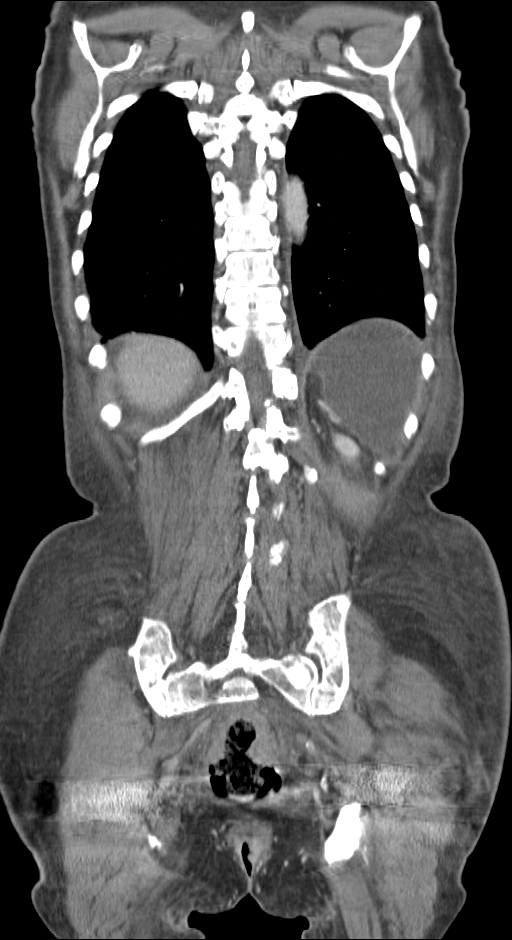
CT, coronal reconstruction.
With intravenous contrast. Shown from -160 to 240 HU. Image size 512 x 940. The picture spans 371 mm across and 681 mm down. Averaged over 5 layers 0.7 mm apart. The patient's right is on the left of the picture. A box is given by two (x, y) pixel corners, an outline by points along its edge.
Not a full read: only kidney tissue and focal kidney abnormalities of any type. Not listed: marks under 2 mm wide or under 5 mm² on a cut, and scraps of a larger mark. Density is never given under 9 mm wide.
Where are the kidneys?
The right kidney is not seen on this cut. Left kidney tissue: (332, 434)-(360, 460).
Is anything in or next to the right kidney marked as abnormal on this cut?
No.
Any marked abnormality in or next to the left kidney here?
No. The left kidney shows no marked abnormality here.